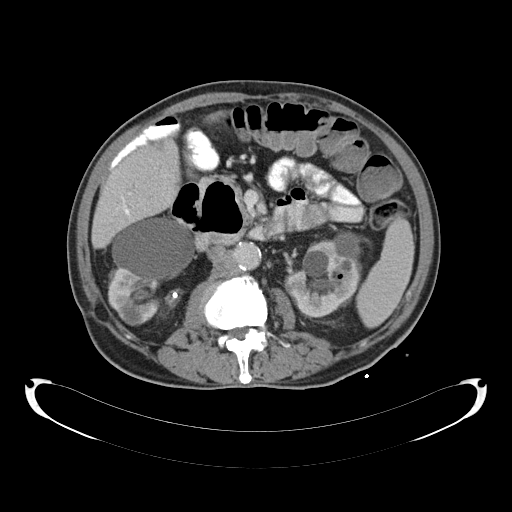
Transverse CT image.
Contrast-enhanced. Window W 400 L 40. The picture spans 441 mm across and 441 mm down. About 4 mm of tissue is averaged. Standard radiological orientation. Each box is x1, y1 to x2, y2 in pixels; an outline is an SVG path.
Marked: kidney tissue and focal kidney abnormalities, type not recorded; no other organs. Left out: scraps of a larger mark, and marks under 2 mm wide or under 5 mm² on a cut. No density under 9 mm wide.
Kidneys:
Right kidney tissue: in two parts, outline M119 268L127 270L139 278L145 280L158 281L156 286L152 288L149 284L138 286L133 290L132 298L134 304L128 303L122 308L123 318L108 302V287L115 279V274Z and outline M150 302H155L156 313L152 318L142 324L141 323L142 318L139 314L140 310L138 305L146 304Z. Left kidney tissue: outline M319 240H334L335 251L338 255L345 258L341 265L343 270L349 271L352 268V264L348 258H355L358 260L361 265V284L357 291L342 303L335 311L325 317H311L305 314H301L297 309L294 300L285 292V278L290 273L297 270L300 271L304 269V272L307 276L306 279L309 292L314 291L320 295H323L328 290L331 285V282L328 276H329L326 274L329 262L328 257L325 255L323 251L318 250H313L306 253L313 242Z.
The right kidney has a focal abnormality of 15 x 7 mm, at x1=107 y1=268 x2=119 y2=286. 72 x 54 mm focal abnormality of the right kidney, outline M152 217L170 218L184 224L189 229L193 237L194 254L188 265L171 277H166L157 280H144L134 276L126 270L119 268L116 265L112 257V242L113 239L119 233L131 224L139 220Z; about 15 HU inside, close to water in density. 22 x 17 mm focal abnormality of the right kidney, posterior part, at x1=121 y1=302 x2=143 y2=327; mean about 25 HU, hypodense to the adjacent parenchyma (75 HU). The left kidney has a focal abnormality of 25 x 23 mm, anterior part, at x1=302 y1=249 x2=330 y2=279; attenuation near 0 HU, close to water in density. The left kidney has a focal abnormality of 34 x 23 mm, anterolateral part, at x1=333 y1=231 x2=362 y2=272; mean about 20 HU, close to water in density, hypodense to the adjacent parenchyma (80 HU).